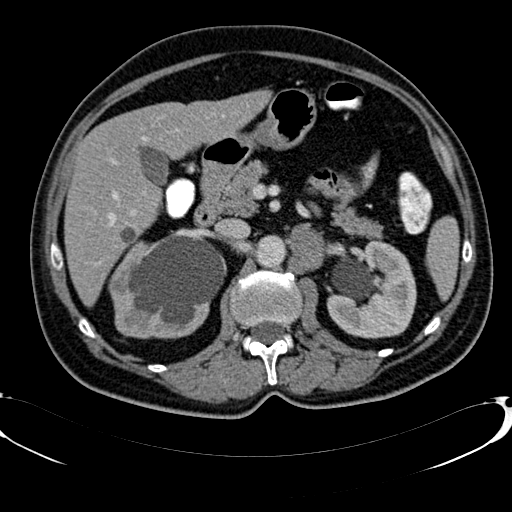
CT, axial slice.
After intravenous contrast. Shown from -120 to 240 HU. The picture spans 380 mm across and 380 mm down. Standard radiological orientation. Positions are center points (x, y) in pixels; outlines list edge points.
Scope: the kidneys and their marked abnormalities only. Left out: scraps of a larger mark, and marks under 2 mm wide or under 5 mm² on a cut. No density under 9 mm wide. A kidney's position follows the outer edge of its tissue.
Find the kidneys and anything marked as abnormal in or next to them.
Right kidney tissue: outline (139, 242) (144, 242) (147, 244) (150, 255) (144, 258) (134, 272) (130, 283) (130, 298) (139, 309) (150, 313) (160, 313) (166, 321) (179, 323) (182, 323) (188, 320) (193, 315) (194, 310) (199, 305) (207, 304) (207, 316) (202, 324) (192, 335) (179, 339) (138, 339) (122, 334) (117, 328) (114, 313) (114, 303) (109, 293) (109, 284) (115, 271) (130, 250) (130, 248), at the level of its middle third. Left kidney tissue: outline (372, 241) (381, 241) (382, 243) (392, 245) (394, 248) (406, 256) (415, 279) (416, 305) (414, 315) (412, 316) (410, 325) (407, 329) (402, 334) (396, 335) (395, 337) (365, 338) (346, 333) (331, 319) (329, 311) (327, 310) (327, 299) (331, 295) (345, 296) (346, 298) (353, 299) (358, 307) (361, 307) (367, 306) (371, 301) (373, 295) (380, 295) (383, 293) (385, 276) (379, 269) (369, 267) (368, 262) (366, 261) (365, 248) (366, 245) (371, 243); the slice crosses its middle third.
Right renal focal lesion, at center (118, 285); seen only at its margin on this cut.
The left kidney shows no marked focal lesion here.